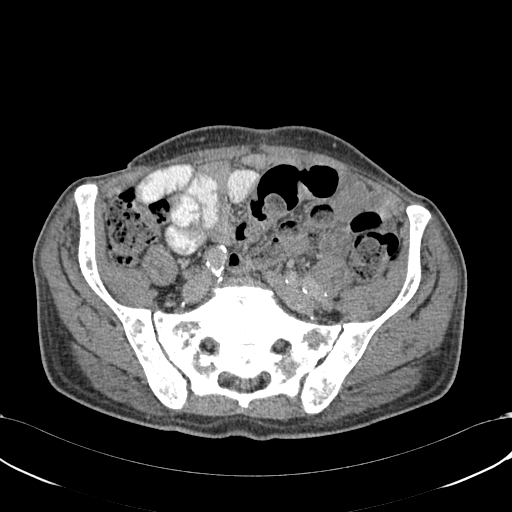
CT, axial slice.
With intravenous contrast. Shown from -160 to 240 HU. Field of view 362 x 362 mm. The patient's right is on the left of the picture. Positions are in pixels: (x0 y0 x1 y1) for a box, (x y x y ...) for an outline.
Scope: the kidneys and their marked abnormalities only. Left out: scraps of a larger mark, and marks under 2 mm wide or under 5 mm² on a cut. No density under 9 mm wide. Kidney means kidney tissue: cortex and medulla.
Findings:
This slice is about 7 cm below the level of the kidneys and shows no kidney.